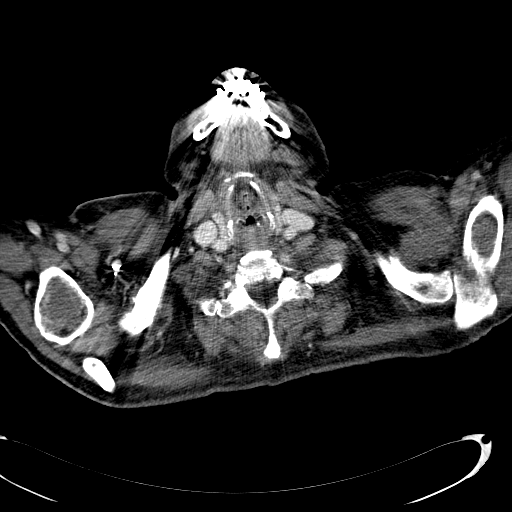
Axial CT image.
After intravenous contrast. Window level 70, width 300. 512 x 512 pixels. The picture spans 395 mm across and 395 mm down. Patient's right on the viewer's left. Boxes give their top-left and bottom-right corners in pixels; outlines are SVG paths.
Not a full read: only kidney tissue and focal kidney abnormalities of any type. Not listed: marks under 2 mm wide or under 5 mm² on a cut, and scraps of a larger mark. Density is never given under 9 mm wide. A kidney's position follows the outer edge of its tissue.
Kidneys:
The slice lies above the level of the kidneys, by roughly 26 cm; no kidney tissue is cut.